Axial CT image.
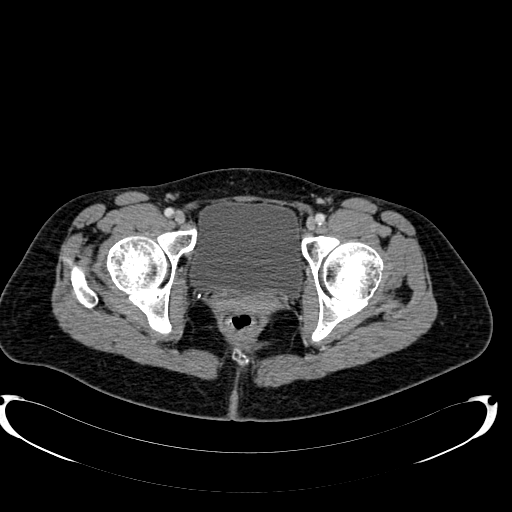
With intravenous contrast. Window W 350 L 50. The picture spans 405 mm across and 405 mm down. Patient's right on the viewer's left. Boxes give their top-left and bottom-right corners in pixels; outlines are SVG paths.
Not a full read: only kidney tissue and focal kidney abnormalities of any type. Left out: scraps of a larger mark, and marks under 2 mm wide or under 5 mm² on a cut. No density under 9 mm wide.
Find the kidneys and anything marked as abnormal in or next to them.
This slice is about 18 cm below the level of the kidney and shows no kidney.